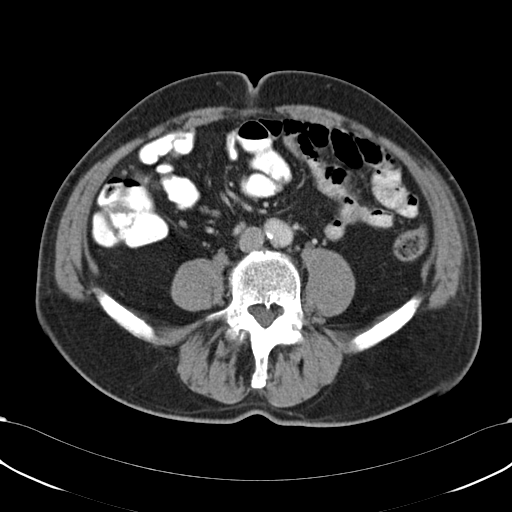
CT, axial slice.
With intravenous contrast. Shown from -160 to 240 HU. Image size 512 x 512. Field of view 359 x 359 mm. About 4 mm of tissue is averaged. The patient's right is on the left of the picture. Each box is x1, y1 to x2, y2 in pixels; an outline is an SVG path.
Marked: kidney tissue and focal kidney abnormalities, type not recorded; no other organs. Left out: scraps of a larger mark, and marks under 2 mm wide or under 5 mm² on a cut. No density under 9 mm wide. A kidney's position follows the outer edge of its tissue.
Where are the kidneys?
This slice is less than 3 cm below the level of the kidneys and shows no kidney.
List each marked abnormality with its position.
None.